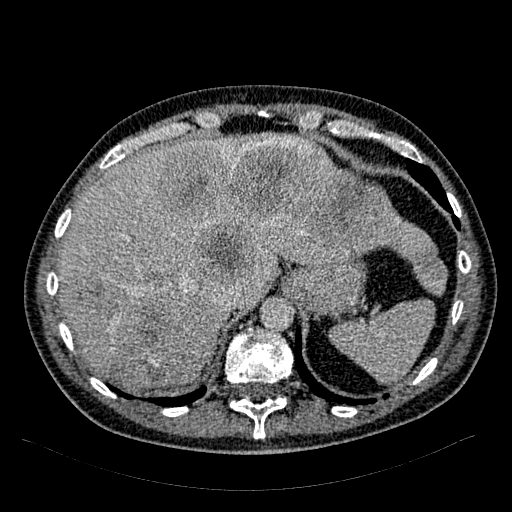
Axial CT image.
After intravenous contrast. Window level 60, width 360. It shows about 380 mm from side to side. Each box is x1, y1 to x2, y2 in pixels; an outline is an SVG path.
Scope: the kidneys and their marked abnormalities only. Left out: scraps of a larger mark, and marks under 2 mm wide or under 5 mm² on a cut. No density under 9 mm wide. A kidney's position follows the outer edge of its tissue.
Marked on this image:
This slice is less than 3 cm above the level of the kidneys and shows no kidney.